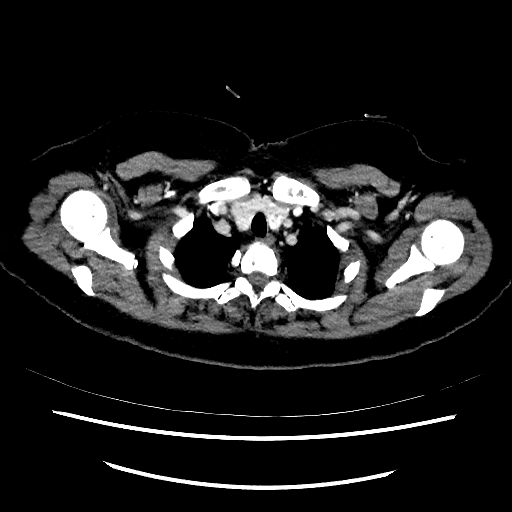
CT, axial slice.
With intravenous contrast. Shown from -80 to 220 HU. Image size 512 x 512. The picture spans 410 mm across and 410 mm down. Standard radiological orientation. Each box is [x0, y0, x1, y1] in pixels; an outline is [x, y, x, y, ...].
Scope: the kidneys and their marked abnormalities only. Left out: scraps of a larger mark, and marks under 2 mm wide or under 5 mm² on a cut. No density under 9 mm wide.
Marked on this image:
The slice lies above the level of the kidneys, by roughly 23 cm; no kidney tissue is cut.